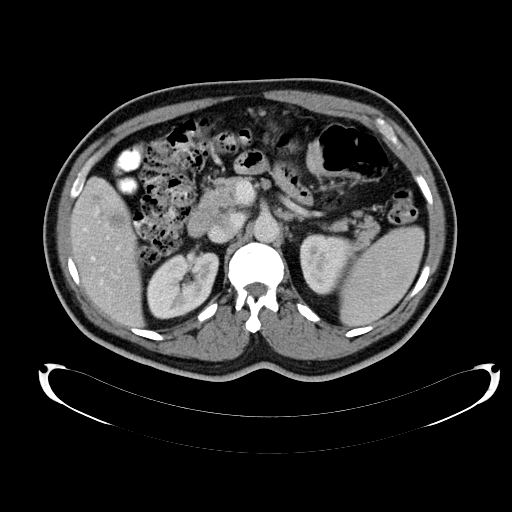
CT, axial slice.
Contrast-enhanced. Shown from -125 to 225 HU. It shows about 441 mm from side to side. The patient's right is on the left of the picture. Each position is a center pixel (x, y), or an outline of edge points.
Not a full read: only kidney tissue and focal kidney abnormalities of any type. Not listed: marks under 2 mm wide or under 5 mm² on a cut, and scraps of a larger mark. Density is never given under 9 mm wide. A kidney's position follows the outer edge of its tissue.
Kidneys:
Right kidney tissue: outline (205, 253) (212, 253) (216, 255) (219, 260) (215, 281) (206, 299) (196, 308) (183, 314) (185, 315) (179, 315) (178, 317) (171, 318) (159, 318) (154, 316) (149, 306) (148, 289) (151, 279) (156, 271) (167, 261) (176, 256) (182, 256) (185, 258) (185, 260) (193, 260) (195, 258) (194, 257). Left kidney tissue: outline (311, 236) (322, 236) (332, 240) (345, 240) (349, 242) (353, 247) (353, 254) (344, 267) (336, 287) (332, 292) (328, 294) (319, 294) (312, 290) (301, 267) (301, 246) (304, 241); the slice crosses its upper third.
No focal abnormality is marked in either kidney on this image.